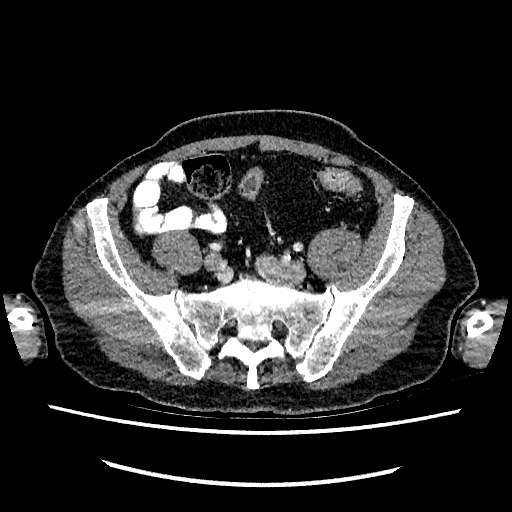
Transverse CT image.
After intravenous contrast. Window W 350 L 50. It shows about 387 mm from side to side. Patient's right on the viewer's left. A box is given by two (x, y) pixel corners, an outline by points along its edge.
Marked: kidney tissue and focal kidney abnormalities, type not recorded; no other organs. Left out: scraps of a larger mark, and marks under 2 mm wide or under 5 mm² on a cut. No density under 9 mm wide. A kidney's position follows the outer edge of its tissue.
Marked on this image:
This slice is roughly 10 cm below the level of the kidney and shows no kidney.